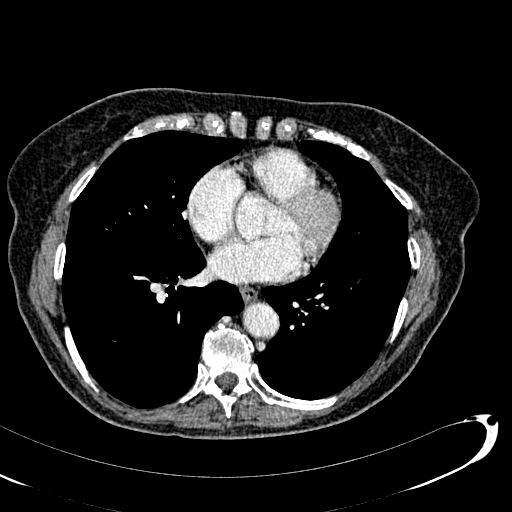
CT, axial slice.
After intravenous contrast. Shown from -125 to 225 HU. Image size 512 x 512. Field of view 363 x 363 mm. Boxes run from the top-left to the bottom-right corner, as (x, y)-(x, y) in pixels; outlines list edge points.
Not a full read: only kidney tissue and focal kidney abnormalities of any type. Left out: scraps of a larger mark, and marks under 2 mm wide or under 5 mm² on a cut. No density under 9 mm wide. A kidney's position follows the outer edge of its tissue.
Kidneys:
This slice is about 10 cm above the level of the kidneys and shows no kidney.